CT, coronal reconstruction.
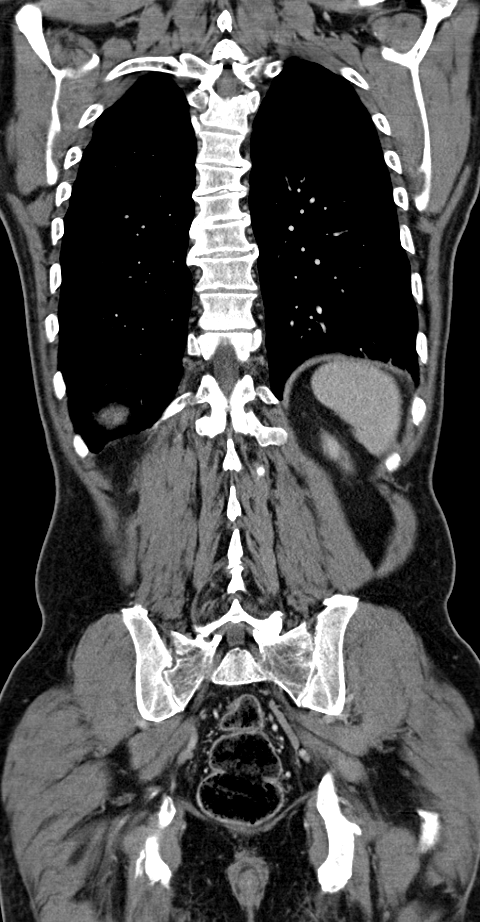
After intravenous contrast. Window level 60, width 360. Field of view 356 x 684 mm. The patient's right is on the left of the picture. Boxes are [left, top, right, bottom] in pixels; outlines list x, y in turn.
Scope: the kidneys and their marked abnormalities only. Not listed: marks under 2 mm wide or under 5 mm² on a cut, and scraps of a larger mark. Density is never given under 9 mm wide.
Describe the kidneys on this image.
No right kidney on this image. Left kidney [320, 433, 344, 459].
The left kidney shows no marked lesion here.